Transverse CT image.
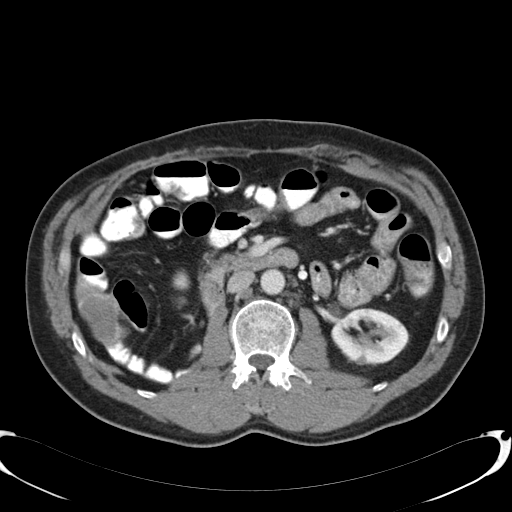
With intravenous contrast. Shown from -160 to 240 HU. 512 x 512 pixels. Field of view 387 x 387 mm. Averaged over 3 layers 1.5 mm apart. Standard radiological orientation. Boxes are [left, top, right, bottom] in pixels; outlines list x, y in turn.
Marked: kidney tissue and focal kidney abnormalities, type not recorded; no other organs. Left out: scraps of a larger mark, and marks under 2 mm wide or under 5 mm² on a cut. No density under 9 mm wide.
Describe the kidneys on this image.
There is no right kidney. Left kidney tissue: outline [359, 309, 366, 309, 366, 312, 367, 312, 368, 309, 385, 312, 386, 314, 393, 316, 395, 319, 397, 319, 404, 325, 408, 333, 408, 341, 404, 349, 392, 360, 386, 361, 385, 363, 367, 363, 367, 359, 364, 355, 362, 355, 357, 360, 352, 360, 350, 357, 348, 357, 341, 351, 339, 346, 333, 340, 332, 329, 336, 323, 338, 323, 340, 319, 343, 319, 351, 312], at the level of its lower third.
| Finding and side | Description | Size on this cut | Attenuation | Position |
|---|---|---|---|---|
| abnormality, left kidney | posterior part | 8 mm | - | [356, 354, 368, 365] |